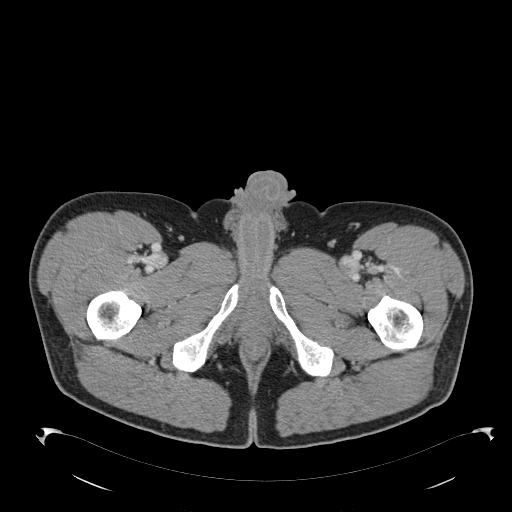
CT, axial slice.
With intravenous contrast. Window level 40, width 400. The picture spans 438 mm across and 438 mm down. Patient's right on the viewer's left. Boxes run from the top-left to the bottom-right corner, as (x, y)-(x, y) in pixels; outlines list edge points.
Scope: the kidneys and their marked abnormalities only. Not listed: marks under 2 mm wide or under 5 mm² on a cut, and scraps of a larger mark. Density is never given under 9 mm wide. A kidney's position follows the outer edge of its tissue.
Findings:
No kidney is on this slice, which lies about 22 cm below the level of the kidneys.